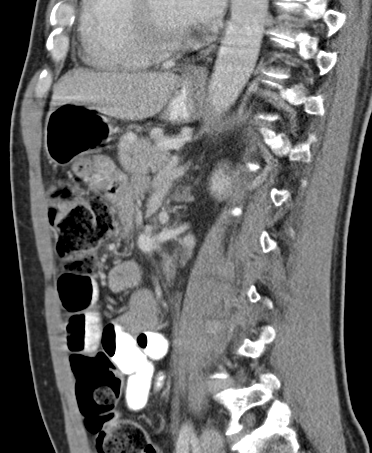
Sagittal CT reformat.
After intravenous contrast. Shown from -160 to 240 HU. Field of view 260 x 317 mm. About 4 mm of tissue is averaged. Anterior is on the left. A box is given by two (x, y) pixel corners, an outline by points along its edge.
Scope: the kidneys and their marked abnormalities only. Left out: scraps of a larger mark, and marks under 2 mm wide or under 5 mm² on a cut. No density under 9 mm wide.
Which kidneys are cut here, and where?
Left kidney tissue: outline (220, 169) (224, 169) (227, 172) (228, 189) (227, 194) (225, 196) (217, 197) (211, 190) (211, 179) (212, 176).
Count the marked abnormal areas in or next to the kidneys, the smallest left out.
None.
No abnormality is recorded in the left kidney on this cut.